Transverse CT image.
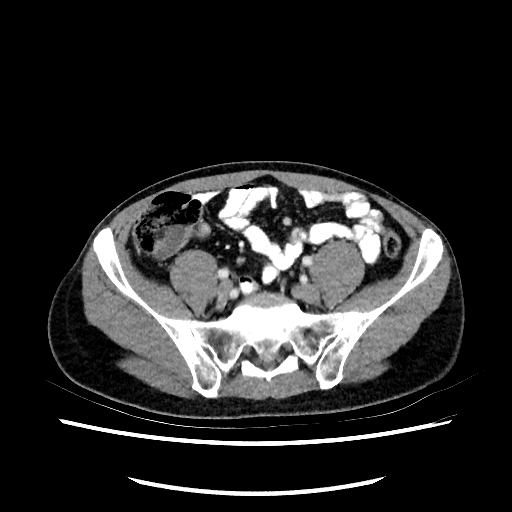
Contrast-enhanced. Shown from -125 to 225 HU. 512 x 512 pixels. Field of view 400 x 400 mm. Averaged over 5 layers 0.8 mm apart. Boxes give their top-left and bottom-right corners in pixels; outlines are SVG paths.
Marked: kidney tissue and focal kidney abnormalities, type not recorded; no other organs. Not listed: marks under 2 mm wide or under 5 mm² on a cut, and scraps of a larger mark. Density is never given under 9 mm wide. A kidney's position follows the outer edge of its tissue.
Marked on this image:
This slice is roughly 9 cm below the level of the kidneys and shows no kidney.